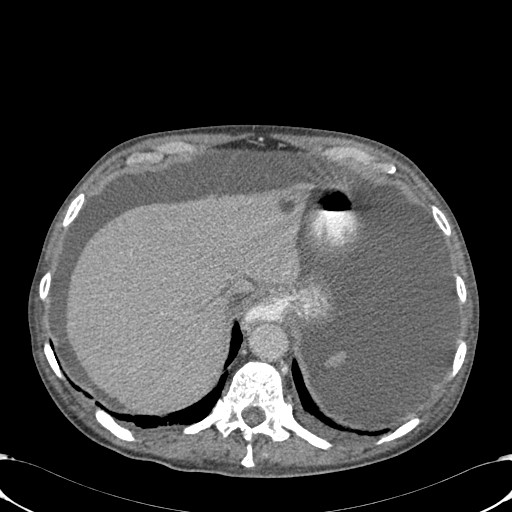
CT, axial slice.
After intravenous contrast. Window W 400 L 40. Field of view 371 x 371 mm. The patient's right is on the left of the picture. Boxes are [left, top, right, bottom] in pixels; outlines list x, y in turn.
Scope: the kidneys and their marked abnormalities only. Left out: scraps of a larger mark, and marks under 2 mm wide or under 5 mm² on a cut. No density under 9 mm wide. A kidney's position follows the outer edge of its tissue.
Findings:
The slice lies above the level of the kidneys, by about 6 cm; no kidney tissue is cut.